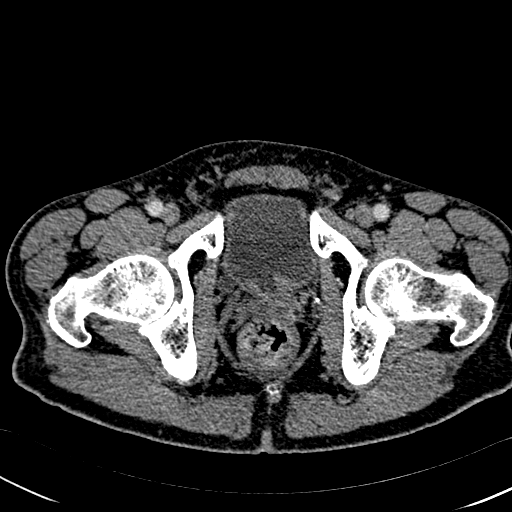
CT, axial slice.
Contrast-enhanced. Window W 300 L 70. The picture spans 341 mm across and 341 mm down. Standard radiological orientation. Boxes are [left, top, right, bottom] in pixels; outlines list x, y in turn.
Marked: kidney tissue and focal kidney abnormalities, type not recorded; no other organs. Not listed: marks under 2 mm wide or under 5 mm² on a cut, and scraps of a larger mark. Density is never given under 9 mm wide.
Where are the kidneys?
The slice lies below the level of the kidneys, by about 19 cm; no kidney tissue is cut.
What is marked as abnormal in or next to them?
None.